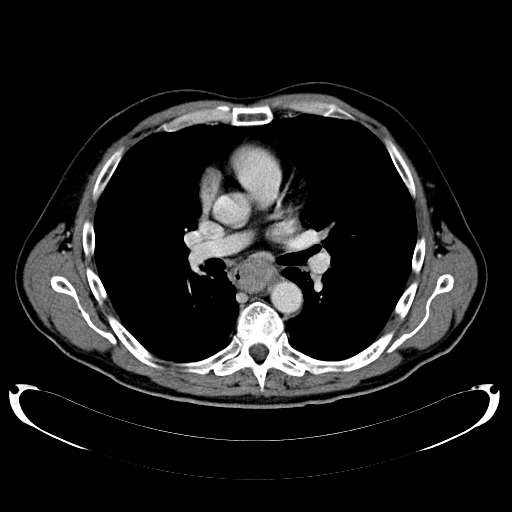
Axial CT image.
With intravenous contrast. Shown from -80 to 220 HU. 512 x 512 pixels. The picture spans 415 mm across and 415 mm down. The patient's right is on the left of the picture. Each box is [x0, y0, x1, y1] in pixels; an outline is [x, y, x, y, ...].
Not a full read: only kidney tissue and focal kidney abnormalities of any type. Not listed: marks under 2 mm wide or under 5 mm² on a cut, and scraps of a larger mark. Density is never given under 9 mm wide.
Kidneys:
No kidney is on this slice, which lies roughly 14 cm above the level of the kidneys.